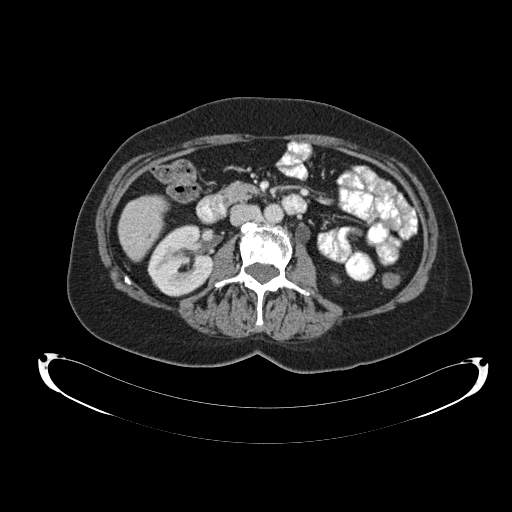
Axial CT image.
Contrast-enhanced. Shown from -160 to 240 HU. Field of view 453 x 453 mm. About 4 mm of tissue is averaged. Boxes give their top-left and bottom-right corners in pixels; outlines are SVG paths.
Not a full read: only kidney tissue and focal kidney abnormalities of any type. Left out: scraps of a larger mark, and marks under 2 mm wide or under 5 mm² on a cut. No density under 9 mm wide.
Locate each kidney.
Right kidney tissue: outline M186 226L198 227L199 238L190 247L184 248L181 251V257L183 262L179 269V271L187 272L193 268L194 262L198 257H209L212 262L211 274L205 283L189 294L180 296L167 295L163 293L161 290H159L154 284V281L149 274V264L151 257L153 256L159 243L167 235L175 231L176 229Z, at the level of its mid portion. Left kidney x1=329 y1=273 x2=341 y2=286.
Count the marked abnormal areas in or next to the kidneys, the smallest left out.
None.
No focal abnormality is marked in either kidney on this image.